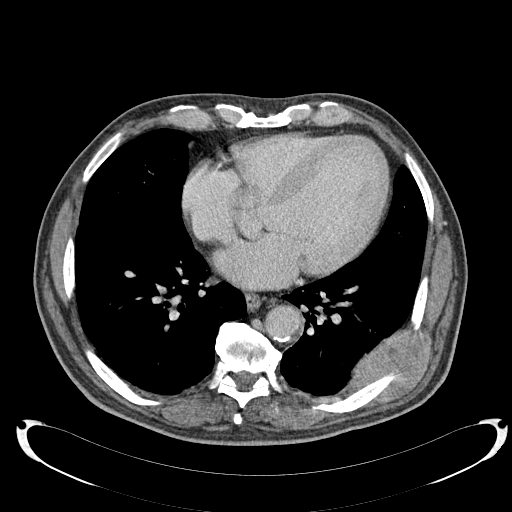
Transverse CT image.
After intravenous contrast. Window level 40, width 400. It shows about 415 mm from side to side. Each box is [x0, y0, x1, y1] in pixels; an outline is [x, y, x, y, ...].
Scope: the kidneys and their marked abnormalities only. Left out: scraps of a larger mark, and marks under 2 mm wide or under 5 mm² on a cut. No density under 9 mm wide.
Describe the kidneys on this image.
This slice is roughly 12 cm above the level of the kidneys and shows no kidney.